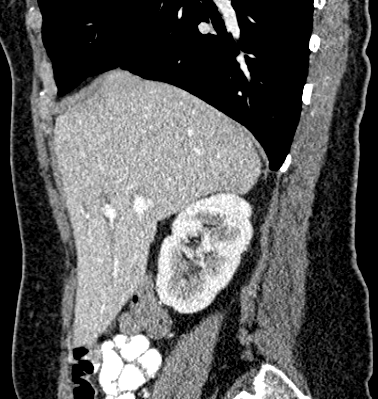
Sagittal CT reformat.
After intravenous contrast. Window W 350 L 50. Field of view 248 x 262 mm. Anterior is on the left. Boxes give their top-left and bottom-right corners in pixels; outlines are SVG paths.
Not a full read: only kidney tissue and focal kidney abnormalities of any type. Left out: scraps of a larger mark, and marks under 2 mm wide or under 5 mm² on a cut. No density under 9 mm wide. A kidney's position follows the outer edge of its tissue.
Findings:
Right kidney tissue: outline M219 193H235L251 205V216L249 219L253 227V235L250 244L241 257L240 264L231 281L224 287L206 309L190 314L179 313L169 305L161 301L156 288L161 243L165 237L171 234V227L174 218L182 210L200 199L210 197Z.
No focal abnormality is marked in the right kidney on this image.